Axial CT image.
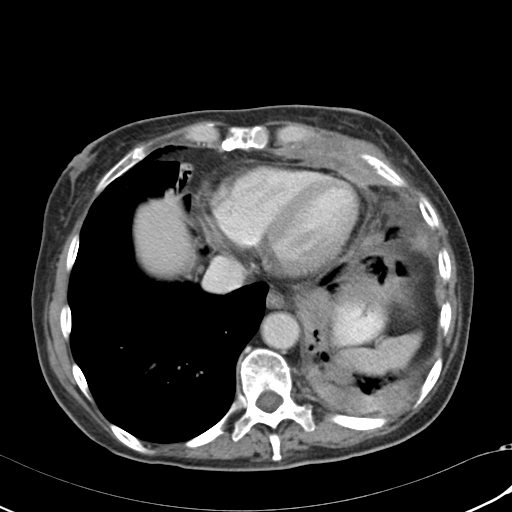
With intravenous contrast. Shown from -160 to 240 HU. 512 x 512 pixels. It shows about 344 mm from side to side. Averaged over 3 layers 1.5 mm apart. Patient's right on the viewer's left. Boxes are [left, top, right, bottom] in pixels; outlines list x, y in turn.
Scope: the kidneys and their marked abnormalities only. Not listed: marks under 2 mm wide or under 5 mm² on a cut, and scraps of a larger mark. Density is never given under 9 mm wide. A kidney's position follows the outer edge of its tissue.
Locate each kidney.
This slice is roughly 6 cm above the level of the kidneys and shows no kidney.
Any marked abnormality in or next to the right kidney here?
No.
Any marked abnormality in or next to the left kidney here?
No.